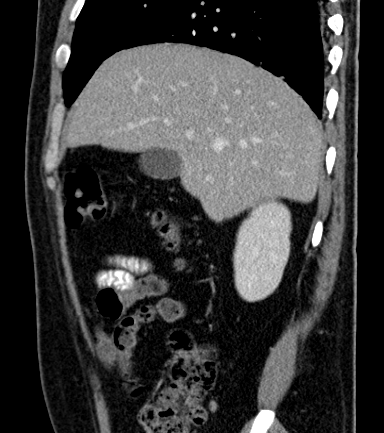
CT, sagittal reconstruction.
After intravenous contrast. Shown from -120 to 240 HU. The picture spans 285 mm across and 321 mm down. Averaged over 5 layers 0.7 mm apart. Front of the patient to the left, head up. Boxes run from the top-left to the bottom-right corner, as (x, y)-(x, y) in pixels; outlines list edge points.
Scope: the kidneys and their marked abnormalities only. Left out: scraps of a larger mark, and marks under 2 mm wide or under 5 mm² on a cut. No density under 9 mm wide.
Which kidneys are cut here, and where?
The right renal parenchyma is at (232, 201)-(293, 304).
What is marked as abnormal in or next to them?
No focal lesion is recorded in the right kidney on this cut.